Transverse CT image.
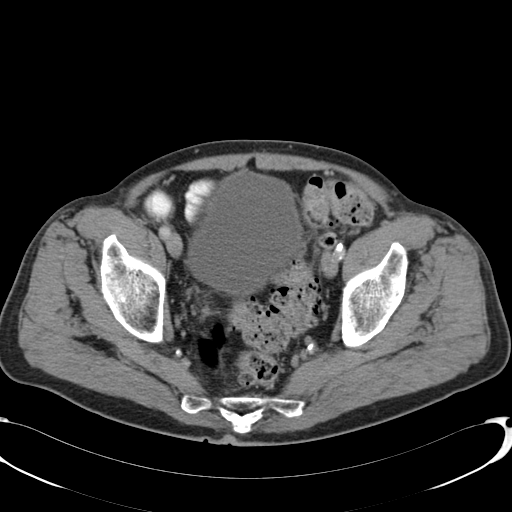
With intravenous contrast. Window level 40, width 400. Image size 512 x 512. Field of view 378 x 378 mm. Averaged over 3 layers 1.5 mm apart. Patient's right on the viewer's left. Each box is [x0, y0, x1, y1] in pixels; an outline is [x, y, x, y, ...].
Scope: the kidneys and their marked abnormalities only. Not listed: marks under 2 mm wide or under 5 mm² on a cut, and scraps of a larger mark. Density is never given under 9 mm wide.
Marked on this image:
The slice lies below the level of the kidneys, by roughly 10 cm; no kidney tissue is cut.